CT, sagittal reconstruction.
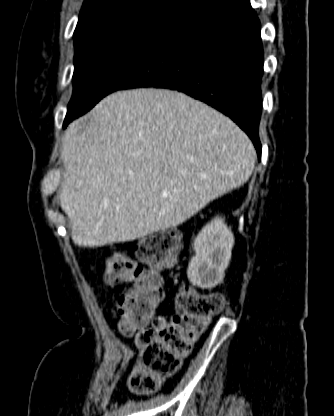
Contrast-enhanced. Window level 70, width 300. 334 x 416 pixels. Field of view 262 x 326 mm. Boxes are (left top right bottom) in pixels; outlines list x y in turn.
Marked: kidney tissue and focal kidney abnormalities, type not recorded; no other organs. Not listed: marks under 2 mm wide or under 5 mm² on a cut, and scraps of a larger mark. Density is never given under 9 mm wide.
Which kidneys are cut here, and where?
Right kidney (187 216 234 291).
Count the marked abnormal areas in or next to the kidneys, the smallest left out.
None.
The right kidney shows no marked focal lesion here.